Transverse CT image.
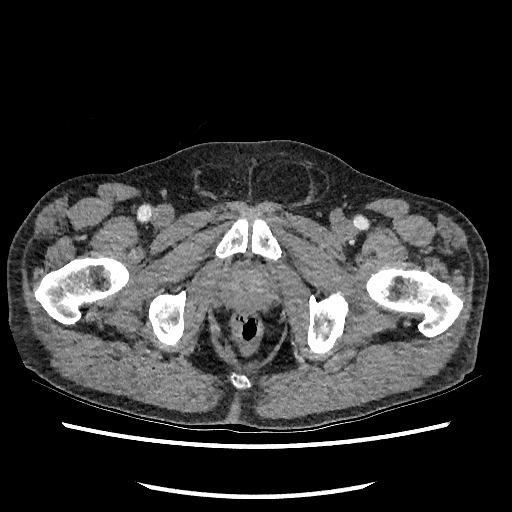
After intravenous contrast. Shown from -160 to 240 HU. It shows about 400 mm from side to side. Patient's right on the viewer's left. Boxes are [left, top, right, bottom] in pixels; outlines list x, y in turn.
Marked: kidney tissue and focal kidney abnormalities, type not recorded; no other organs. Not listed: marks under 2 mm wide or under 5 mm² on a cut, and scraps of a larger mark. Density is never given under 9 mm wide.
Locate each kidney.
The slice lies below the level of the kidneys, by about 21 cm; no kidney tissue is cut.
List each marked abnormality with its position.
None.